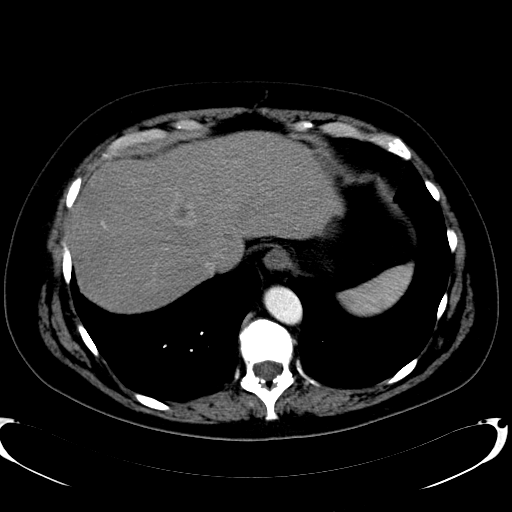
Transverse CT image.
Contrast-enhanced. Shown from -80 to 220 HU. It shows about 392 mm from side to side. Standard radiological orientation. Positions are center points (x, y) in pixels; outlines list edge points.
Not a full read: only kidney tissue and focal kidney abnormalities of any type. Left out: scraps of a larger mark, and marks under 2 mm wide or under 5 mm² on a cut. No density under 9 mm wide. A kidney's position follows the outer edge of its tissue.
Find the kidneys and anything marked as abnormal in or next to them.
No kidney is on this slice, which lies about 6 cm above the level of the kidneys.